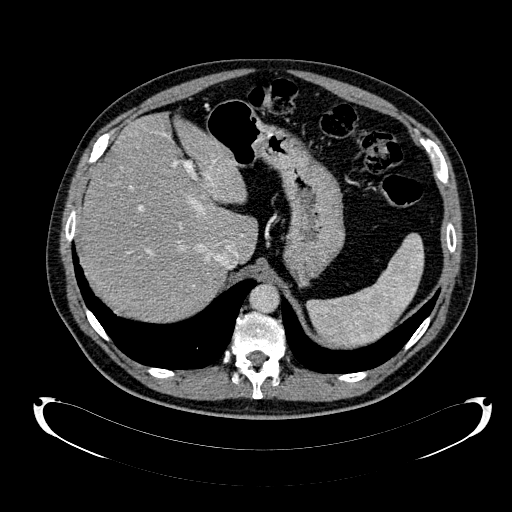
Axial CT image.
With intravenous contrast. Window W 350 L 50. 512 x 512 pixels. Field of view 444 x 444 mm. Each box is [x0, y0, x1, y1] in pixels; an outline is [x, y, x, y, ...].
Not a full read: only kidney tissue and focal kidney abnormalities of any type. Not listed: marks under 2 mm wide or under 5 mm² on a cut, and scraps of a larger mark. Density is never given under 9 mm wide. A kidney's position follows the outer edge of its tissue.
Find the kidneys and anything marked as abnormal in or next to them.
No kidney is on this slice, which lies about 4 cm above the level of the kidneys.